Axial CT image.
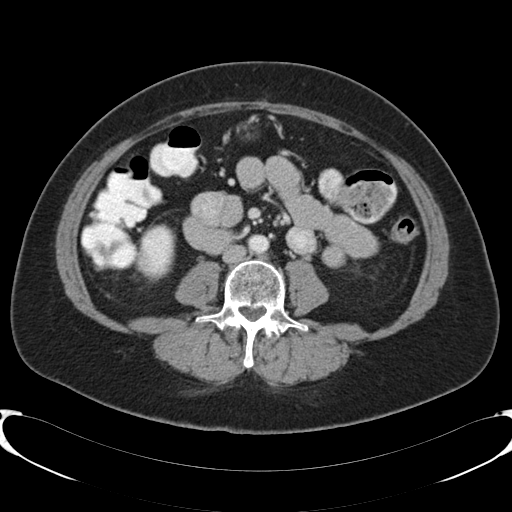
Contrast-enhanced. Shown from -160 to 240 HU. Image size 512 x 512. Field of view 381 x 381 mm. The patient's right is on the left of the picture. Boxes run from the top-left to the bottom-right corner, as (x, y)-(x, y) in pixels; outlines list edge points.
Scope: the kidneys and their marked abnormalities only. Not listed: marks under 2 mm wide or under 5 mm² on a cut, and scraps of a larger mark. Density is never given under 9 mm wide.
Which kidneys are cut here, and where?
Right kidney tissue: outline (159, 226) (169, 229) (173, 237) (171, 263) (168, 271) (165, 274) (160, 276) (151, 276) (148, 275) (140, 267) (141, 241) (147, 232). The left kidney ends at about this level.
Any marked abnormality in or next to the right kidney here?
None to list on this cut.
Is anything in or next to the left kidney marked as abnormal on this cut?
No.